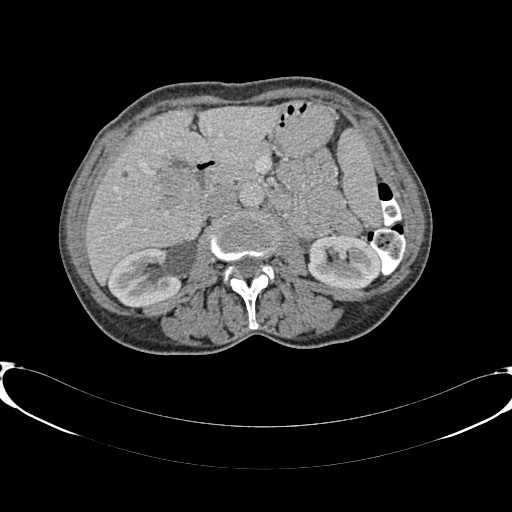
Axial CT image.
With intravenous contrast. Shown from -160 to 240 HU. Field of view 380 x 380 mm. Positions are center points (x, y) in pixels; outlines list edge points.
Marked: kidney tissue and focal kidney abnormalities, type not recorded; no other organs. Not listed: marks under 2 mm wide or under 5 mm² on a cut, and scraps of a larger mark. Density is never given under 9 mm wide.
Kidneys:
Right kidney tissue: outline (146, 249) (160, 249) (162, 252) (165, 252) (167, 254) (166, 263) (160, 265) (151, 265) (149, 267) (146, 273) (147, 279) (149, 281) (155, 281) (163, 277) (173, 276) (180, 281) (180, 289) (175, 296) (166, 301) (158, 302) (149, 306) (130, 307) (121, 302) (112, 293) (109, 288) (109, 278) (111, 278) (117, 266) (126, 257) (135, 252) (140, 252). Left kidney tissue: outline (334, 236) (350, 236) (361, 238) (369, 243) (377, 252) (381, 260) (382, 268) (377, 278) (368, 287) (363, 288) (361, 290) (345, 290) (343, 288) (337, 288) (330, 286) (328, 284) (321, 283) (315, 279) (310, 273) (309, 264) (310, 250) (312, 246) (322, 238).
No focal abnormality is marked in either kidney on this image.